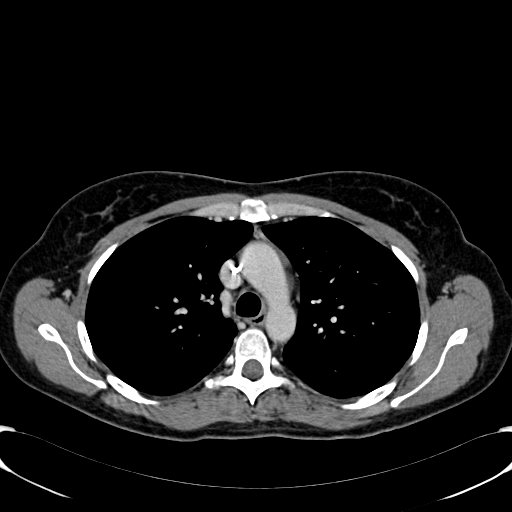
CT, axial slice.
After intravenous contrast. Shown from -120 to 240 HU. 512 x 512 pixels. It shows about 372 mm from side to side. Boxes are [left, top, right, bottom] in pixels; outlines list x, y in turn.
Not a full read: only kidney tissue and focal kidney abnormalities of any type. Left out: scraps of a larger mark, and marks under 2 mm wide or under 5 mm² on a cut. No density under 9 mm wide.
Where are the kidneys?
The slice lies above the level of the kidneys, by roughly 14 cm; no kidney tissue is cut.
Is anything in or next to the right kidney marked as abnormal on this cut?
No.
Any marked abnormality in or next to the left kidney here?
No.